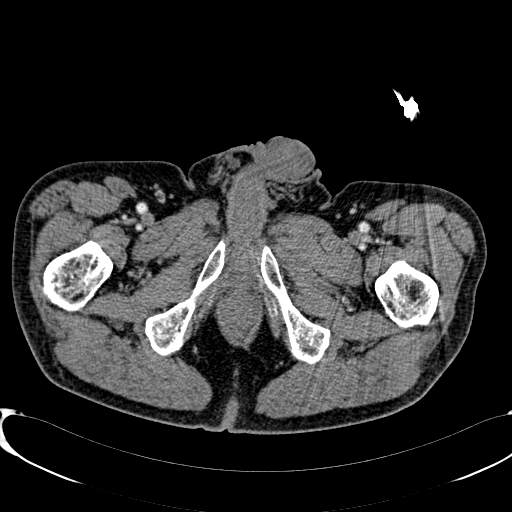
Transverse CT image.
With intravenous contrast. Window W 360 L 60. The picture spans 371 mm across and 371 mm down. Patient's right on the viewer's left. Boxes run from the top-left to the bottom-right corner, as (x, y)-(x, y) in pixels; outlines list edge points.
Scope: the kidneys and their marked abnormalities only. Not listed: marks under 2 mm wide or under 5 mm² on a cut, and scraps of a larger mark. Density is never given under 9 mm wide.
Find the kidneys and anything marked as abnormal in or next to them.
This slice is about 23 cm below the level of the kidneys and shows no kidney.